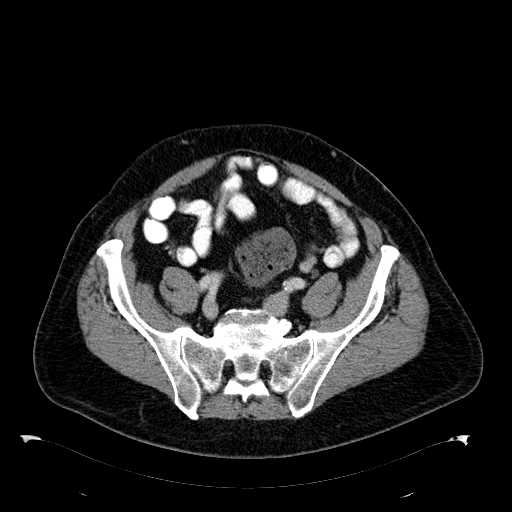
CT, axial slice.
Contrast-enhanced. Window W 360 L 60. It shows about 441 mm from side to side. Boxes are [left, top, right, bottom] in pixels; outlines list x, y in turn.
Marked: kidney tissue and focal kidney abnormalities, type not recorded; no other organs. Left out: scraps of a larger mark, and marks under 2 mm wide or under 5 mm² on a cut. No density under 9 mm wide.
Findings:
The slice lies below the level of the kidneys, by roughly 10 cm; no kidney tissue is cut.